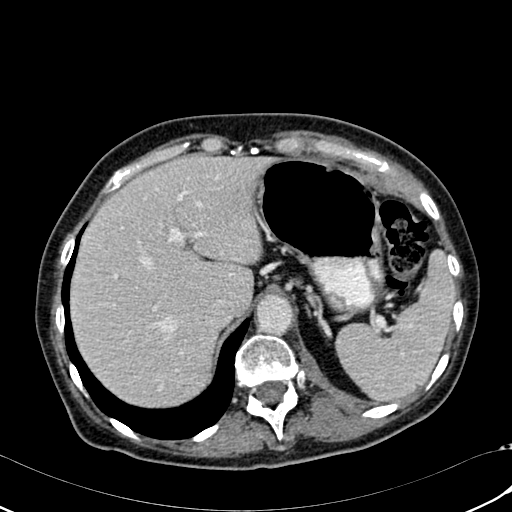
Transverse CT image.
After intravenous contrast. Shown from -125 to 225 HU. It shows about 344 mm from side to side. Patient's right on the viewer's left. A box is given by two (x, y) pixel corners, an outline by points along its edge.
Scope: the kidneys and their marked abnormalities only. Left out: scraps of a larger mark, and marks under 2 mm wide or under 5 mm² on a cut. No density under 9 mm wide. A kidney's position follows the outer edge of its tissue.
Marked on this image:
This slice is less than 3 cm above the level of the kidneys and shows no kidney.